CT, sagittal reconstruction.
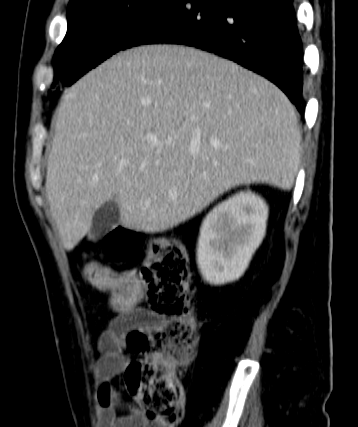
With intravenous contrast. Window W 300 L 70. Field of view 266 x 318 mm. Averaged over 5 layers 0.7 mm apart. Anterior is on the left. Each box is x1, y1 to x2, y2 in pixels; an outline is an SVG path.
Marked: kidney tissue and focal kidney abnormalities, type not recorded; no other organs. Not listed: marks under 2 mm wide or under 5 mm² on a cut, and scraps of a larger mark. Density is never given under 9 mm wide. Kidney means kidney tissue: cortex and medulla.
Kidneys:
Right kidney tissue: x1=194 y1=189 x2=270 y2=288.
The right kidney shows no marked focal lesion here.